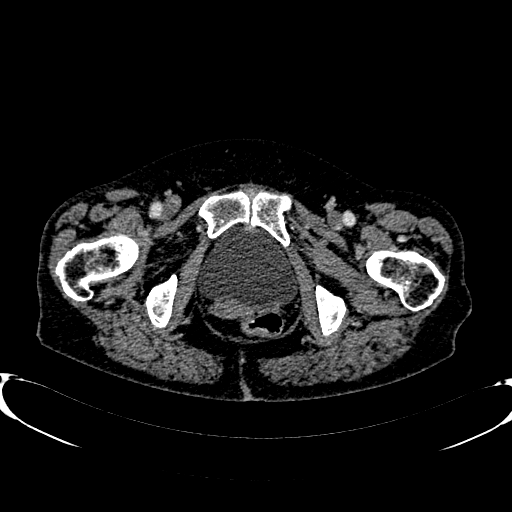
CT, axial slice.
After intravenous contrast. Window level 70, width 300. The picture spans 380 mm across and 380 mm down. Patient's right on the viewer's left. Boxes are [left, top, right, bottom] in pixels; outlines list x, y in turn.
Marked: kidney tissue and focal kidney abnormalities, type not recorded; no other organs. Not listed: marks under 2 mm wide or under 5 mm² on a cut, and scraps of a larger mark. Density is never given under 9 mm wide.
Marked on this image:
The slice lies below the level of the kidney, by roughly 15 cm; no kidney tissue is cut.